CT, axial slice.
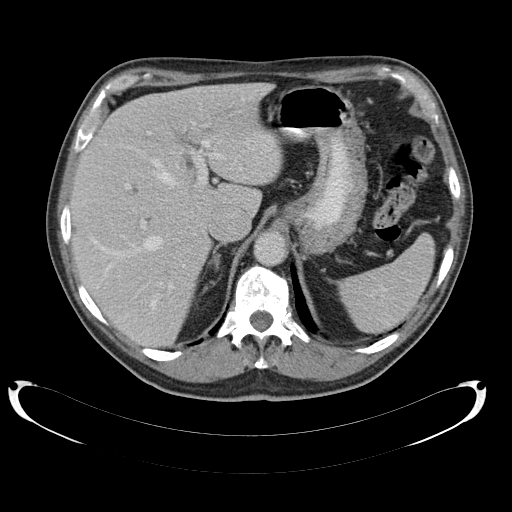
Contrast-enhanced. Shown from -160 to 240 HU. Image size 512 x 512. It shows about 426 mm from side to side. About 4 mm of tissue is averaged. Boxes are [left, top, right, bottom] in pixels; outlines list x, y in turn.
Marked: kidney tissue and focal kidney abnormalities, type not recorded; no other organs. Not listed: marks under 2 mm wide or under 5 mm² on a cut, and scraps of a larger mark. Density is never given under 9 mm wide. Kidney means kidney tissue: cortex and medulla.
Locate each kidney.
This slice is less than 3 cm above the level of the kidneys and shows no kidney.
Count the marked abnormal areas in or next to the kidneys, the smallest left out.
None.